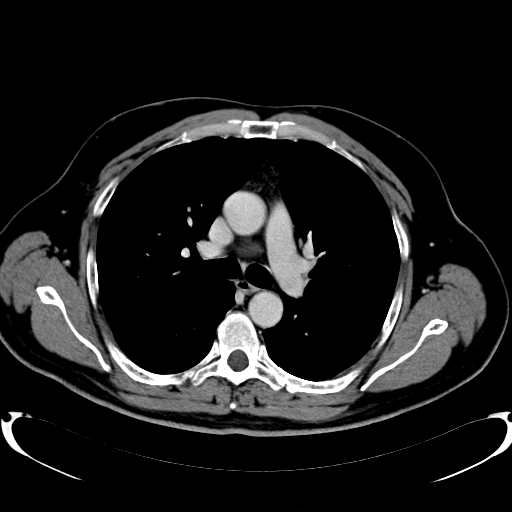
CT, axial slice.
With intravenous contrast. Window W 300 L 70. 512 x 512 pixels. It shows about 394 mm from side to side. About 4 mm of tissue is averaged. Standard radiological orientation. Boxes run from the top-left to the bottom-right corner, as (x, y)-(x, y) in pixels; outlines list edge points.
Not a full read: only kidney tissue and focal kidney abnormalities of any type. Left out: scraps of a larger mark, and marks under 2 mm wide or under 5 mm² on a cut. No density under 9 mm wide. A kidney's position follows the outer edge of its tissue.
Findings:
The slice lies above the level of the kidneys, by about 16 cm; no kidney tissue is cut.